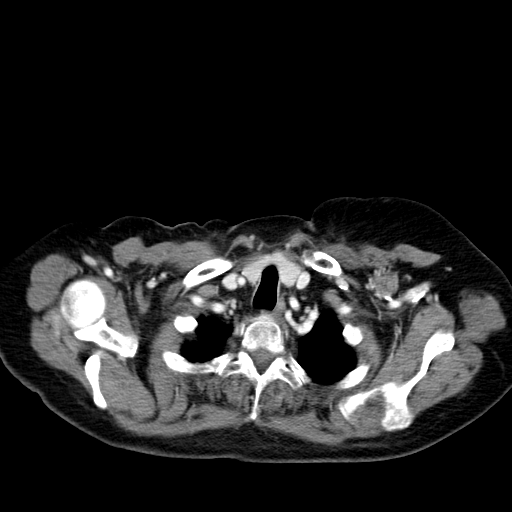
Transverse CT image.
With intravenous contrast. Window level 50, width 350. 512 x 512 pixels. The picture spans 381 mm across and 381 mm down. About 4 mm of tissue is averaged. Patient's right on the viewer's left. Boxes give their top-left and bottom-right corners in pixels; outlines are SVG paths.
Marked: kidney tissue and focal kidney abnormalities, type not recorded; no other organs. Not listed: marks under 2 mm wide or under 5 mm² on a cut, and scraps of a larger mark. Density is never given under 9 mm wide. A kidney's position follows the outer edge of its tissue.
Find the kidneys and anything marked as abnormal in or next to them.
The slice lies above the level of the kidneys, by about 19 cm; no kidney tissue is cut.